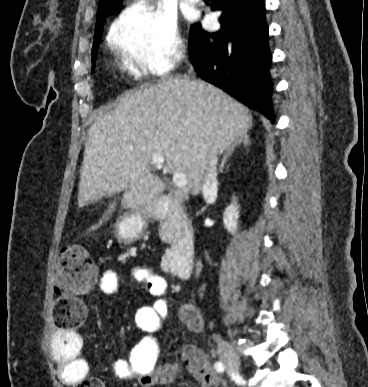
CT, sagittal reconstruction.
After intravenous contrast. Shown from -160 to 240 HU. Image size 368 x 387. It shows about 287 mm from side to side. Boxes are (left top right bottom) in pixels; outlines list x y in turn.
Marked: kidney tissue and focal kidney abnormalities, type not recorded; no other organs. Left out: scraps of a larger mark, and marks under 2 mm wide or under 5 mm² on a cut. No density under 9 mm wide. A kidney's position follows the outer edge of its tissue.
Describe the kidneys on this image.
Right kidney tissue: (223 203 239 233).
The right kidney shows no marked abnormality here.